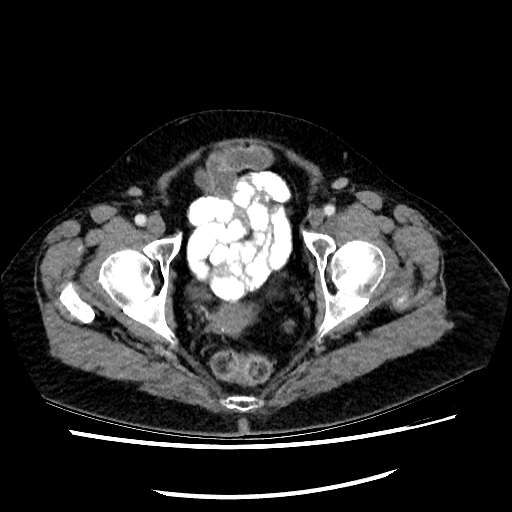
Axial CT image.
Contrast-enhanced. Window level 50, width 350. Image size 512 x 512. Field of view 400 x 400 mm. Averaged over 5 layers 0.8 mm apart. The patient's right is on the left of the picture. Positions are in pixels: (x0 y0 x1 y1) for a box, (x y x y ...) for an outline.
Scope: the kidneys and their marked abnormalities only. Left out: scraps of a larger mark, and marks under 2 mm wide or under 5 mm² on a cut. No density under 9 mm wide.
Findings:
No kidney is on this slice, which lies about 13 cm below the level of the kidneys.